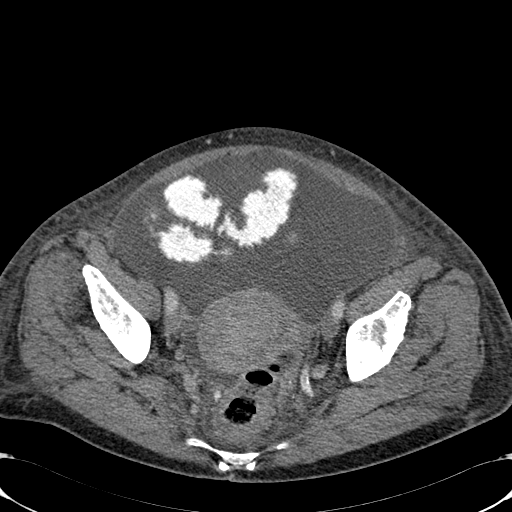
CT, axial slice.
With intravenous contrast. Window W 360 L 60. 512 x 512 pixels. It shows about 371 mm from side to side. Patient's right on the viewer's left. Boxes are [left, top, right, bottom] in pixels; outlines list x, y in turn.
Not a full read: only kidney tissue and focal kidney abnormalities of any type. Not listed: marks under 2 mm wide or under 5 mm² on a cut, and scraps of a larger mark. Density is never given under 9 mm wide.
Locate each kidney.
This slice is about 11 cm below the level of the kidneys and shows no kidney.
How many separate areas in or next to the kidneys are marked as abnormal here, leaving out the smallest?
None.